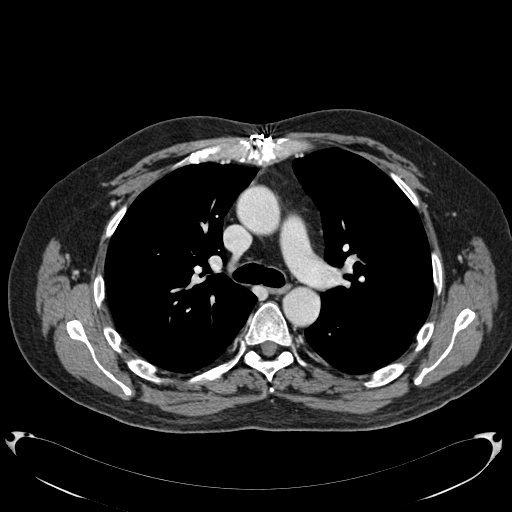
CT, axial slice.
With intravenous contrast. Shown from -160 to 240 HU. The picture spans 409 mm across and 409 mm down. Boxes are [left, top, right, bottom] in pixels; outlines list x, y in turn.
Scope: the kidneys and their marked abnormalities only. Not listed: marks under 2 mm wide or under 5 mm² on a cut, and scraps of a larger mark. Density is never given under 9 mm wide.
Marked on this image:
The slice lies above the level of the kidneys, by about 15 cm; no kidney tissue is cut.